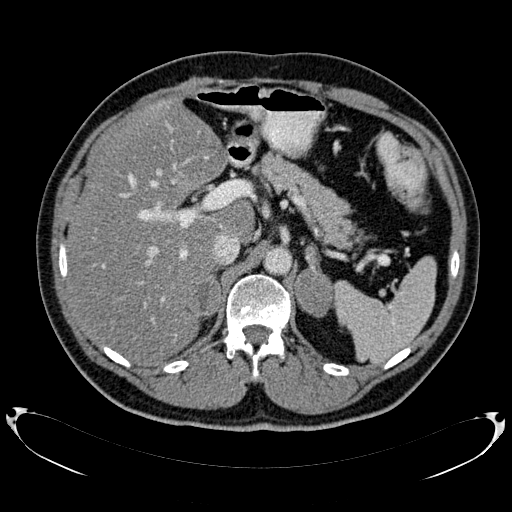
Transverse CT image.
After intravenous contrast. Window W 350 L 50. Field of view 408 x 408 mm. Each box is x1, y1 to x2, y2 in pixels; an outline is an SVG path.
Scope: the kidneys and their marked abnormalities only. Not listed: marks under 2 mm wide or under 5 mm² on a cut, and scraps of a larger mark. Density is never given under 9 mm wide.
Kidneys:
No kidney is on this slice, which lies less than 3 cm above the level of the kidneys.